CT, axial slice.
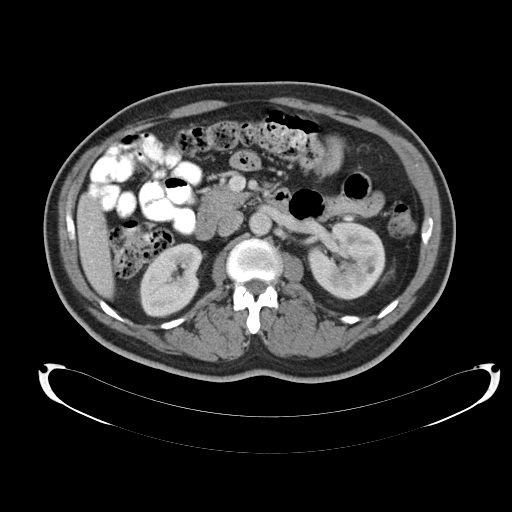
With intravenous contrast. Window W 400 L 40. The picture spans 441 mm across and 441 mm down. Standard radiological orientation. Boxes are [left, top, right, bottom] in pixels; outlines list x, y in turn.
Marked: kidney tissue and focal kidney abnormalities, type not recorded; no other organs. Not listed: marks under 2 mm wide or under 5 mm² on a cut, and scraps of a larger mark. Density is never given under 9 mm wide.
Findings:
Right kidney tissue: outline [181, 244, 190, 244, 194, 246, 201, 254, 201, 263, 196, 270, 198, 288, 193, 298, 181, 310, 166, 316, 151, 316, 145, 311, 141, 299, 141, 284, 144, 275, 153, 260, 159, 254, 174, 246]. Left kidney tissue: outline [338, 223, 355, 223, 366, 226, 367, 228, 373, 230, 381, 239, 384, 248, 385, 264, 383, 272, 380, 277, 378, 278, 374, 286, 365, 295, 353, 298, 352, 300, 345, 300, 344, 298, 334, 296, 329, 291, 320, 286, 315, 277, 313, 276, 310, 267, 309, 254, 312, 248, 315, 247, 320, 248, 320, 250, 339, 267, 344, 267, 345, 271, 347, 271, 348, 269, 356, 265, 355, 261, 352, 259, 351, 254, 348, 251, 348, 248, 340, 244, 332, 235, 333, 226], at the level of its middle third.
Focal lesion of the left kidney, lateral part, 0.7 x 0.6 cm, at [366, 265, 376, 274].
The right kidney shows no marked focal lesion here.